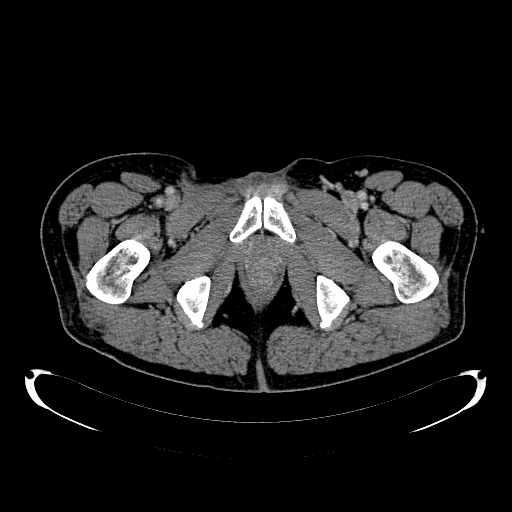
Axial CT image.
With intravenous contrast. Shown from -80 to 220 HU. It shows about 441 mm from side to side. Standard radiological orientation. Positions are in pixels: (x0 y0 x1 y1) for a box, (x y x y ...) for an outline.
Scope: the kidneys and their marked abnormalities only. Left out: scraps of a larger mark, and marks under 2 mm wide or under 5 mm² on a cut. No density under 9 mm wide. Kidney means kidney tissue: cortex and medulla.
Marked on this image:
This slice is about 19 cm below the level of the kidneys and shows no kidney.